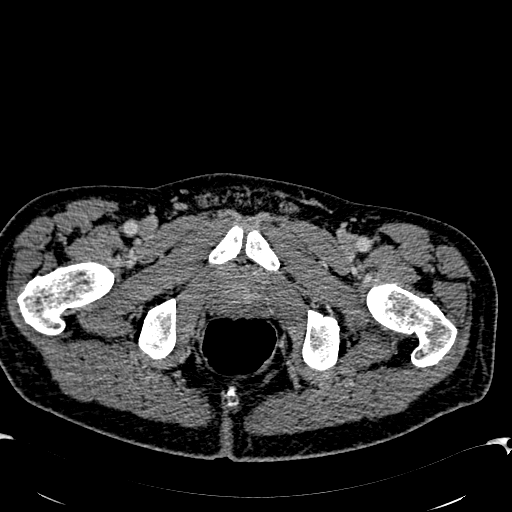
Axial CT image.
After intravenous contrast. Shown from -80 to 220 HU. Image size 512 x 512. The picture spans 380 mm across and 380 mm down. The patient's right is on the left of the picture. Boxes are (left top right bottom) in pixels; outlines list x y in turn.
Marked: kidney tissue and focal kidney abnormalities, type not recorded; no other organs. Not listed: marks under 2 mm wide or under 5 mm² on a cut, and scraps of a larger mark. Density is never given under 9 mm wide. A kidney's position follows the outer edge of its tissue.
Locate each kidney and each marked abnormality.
No kidney is on this slice, which lies about 13 cm below the level of the kidneys.